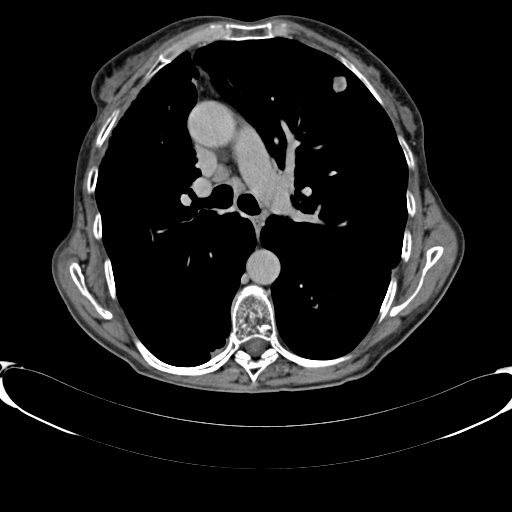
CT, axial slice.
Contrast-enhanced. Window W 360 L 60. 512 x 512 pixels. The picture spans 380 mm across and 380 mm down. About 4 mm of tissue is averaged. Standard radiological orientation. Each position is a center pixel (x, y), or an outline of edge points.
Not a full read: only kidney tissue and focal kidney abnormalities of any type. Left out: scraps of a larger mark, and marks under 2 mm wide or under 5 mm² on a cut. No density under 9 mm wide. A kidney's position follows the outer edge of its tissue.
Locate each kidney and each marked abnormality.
This slice is roughly 12 cm above the level of the kidneys and shows no kidney.